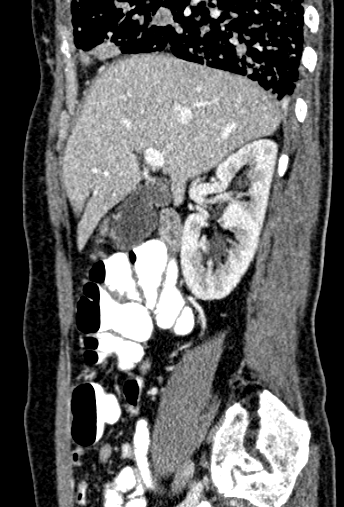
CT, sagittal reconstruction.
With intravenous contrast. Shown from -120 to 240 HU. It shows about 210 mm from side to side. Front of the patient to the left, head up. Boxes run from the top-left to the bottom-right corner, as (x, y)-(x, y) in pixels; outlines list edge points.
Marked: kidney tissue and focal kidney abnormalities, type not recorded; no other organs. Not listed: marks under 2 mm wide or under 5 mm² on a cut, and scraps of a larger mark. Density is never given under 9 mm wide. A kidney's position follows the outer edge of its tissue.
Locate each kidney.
Right kidney tissue: outline (255, 141) (273, 142) (278, 147) (278, 152) (276, 156) (275, 173) (271, 180) (268, 207) (264, 214) (261, 234) (255, 254) (249, 264) (248, 269) (230, 295) (220, 300) (199, 299) (191, 291) (186, 283) (182, 271) (182, 229) (186, 223) (186, 220) (192, 214) (201, 213) (206, 215) (207, 223) (201, 231) (201, 242) (203, 246) (203, 251) (214, 269) (221, 265) (225, 261) (222, 259) (229, 251) (233, 241) (234, 233) (224, 223) (224, 213) (229, 202) (235, 200) (246, 200) (248, 198) (248, 191) (250, 186) (250, 171) (243, 168) (232, 181) (229, 189) (222, 188) (221, 182) (216, 177) (216, 171) (226, 158) (246, 144).
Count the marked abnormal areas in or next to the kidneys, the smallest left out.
One.
- The right kidney has a focal abnormality of 14 by 13 mm, outline (215, 234) (222, 234) (225, 237) (225, 242) (229, 247) (228, 252) (222, 254) (210, 254) (208, 253) (206, 249) (206, 244) (208, 240); average density 15 HU, near water density, darker than the nearby kidney tissue (about 110 HU).